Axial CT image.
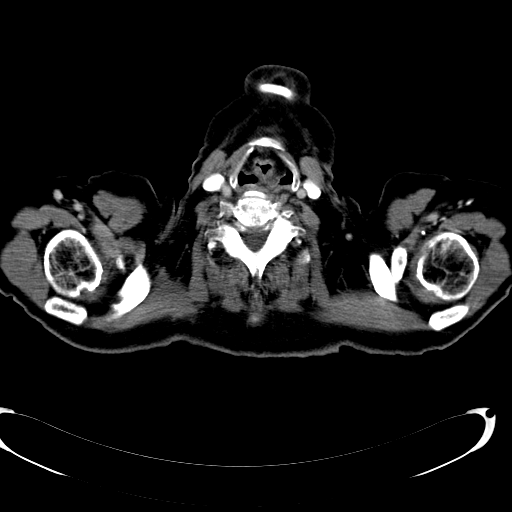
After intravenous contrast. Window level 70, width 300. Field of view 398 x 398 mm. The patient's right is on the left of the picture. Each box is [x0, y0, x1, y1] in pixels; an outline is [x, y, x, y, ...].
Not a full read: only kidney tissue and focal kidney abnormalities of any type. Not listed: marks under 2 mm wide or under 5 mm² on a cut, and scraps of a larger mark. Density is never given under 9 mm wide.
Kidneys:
The slice lies above the level of the kidneys, by about 27 cm; no kidney tissue is cut.